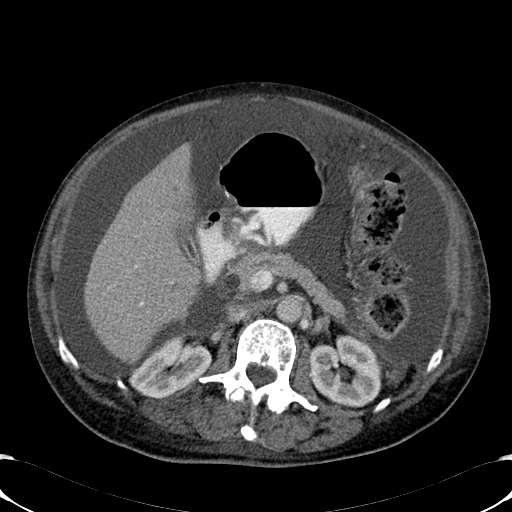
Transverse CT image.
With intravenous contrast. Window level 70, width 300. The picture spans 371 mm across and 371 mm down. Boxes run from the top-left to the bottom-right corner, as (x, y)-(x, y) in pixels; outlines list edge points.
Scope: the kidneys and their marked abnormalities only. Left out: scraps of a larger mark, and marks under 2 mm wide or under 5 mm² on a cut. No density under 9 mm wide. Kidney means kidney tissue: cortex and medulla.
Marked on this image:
Right kidney (128, 336)-(213, 399), at the level of its upper pole. Left kidney tissue: (309, 334)-(381, 409).
No focal abnormality is marked in either kidney on this image.